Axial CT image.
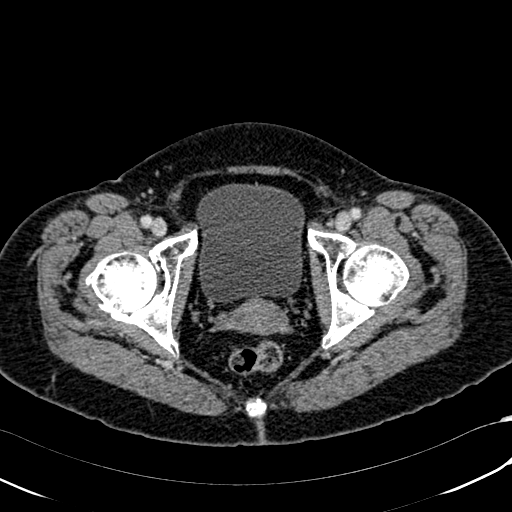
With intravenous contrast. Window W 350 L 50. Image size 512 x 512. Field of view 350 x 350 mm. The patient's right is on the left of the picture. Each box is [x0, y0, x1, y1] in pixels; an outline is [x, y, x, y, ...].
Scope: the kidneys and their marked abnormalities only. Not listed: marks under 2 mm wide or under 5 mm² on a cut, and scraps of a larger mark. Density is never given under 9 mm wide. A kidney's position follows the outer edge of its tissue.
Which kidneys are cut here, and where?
No kidney is on this slice, which lies about 15 cm below the level of the kidneys.
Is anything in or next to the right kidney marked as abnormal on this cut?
No.
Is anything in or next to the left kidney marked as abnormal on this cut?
No.